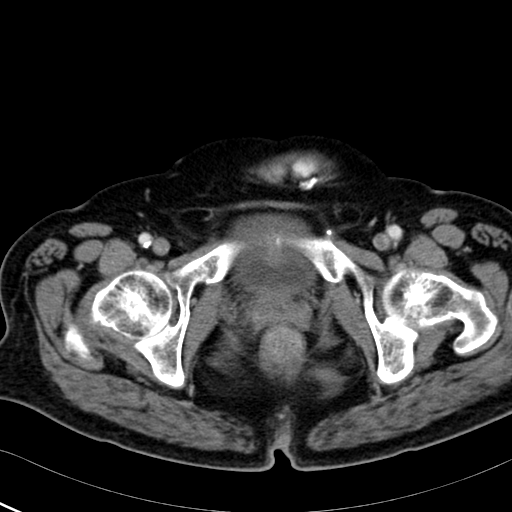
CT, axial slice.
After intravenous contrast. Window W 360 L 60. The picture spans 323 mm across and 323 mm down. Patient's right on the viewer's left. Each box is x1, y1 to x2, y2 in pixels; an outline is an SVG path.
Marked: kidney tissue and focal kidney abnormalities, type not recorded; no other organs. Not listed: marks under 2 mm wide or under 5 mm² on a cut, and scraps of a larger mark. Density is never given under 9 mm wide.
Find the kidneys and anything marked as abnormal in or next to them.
This slice is roughly 17 cm below the level of the kidneys and shows no kidney.